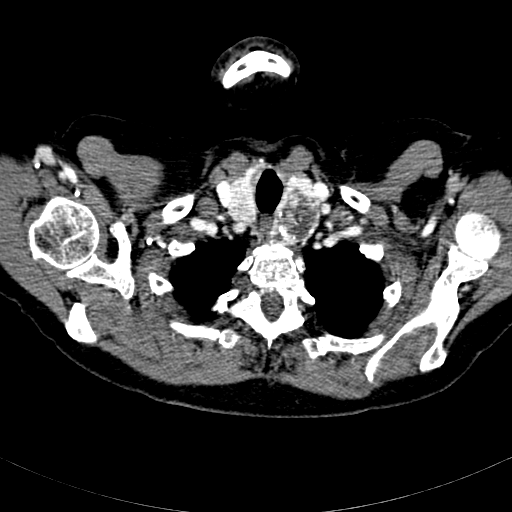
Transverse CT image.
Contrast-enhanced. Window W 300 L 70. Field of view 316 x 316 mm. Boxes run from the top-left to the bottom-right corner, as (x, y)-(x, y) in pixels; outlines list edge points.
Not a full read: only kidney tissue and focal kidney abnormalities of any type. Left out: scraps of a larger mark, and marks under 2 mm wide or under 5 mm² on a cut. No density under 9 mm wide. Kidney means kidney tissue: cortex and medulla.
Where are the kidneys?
No kidney is on this slice, which lies roughly 18 cm above the level of the kidneys.
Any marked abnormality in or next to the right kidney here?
No.
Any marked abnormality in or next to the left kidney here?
No.